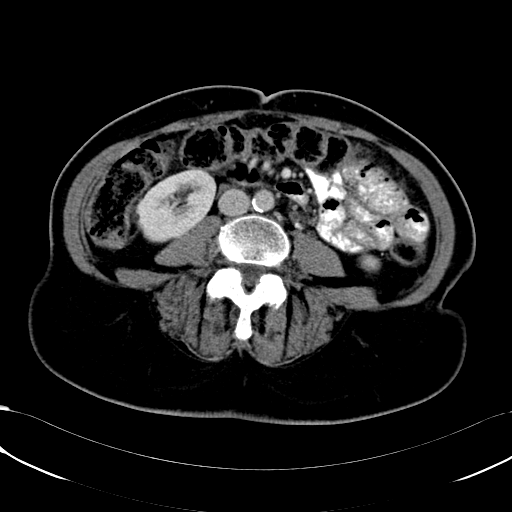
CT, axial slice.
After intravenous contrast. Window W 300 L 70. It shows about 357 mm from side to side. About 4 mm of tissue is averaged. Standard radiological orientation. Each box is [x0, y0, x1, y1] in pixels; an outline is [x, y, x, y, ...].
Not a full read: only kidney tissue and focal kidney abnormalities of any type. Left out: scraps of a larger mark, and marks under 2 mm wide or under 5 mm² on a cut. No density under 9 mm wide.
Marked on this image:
Right kidney tissue: outline [192, 169, 196, 169, 197, 171, 207, 172, 210, 176, 212, 176, 216, 183, 214, 201, 207, 215, 198, 224, 190, 228, 188, 231, 180, 235, 179, 237, 170, 238, 169, 240, 163, 242, 153, 242, 148, 240, 138, 225, 140, 218, 140, 216, 137, 213, 138, 205, 141, 203, 142, 199, 151, 190, 153, 186, 157, 185, 163, 179, 168, 178, 169, 176, 180, 174, 181, 172, 191, 171], at the level of its lower pole. Left kidney tissue: outline [363, 255, 373, 255, 374, 257, 376, 257, 380, 261, 379, 270, 373, 272, 363, 270, 360, 267, 359, 264, 360, 257, 362, 257], at the level of its lower pole.
0.6 x 0.5 cm abnormality of the right kidney, lateral part, at [132, 212, 141, 223].
No abnormality is recorded in the left kidney on this cut.